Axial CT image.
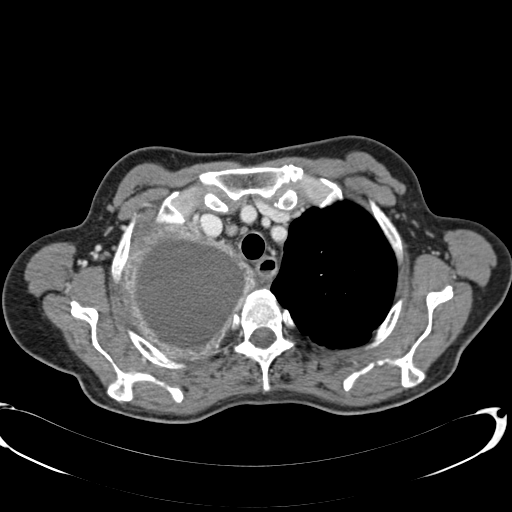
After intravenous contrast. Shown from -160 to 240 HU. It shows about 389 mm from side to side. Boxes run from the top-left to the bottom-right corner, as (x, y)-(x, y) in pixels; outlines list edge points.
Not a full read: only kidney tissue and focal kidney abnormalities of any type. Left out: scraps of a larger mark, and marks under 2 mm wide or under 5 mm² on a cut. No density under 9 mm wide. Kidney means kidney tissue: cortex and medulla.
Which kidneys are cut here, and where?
No kidney is on this slice, which lies roughly 24 cm above the level of the kidney.
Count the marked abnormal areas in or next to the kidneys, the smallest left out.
None.